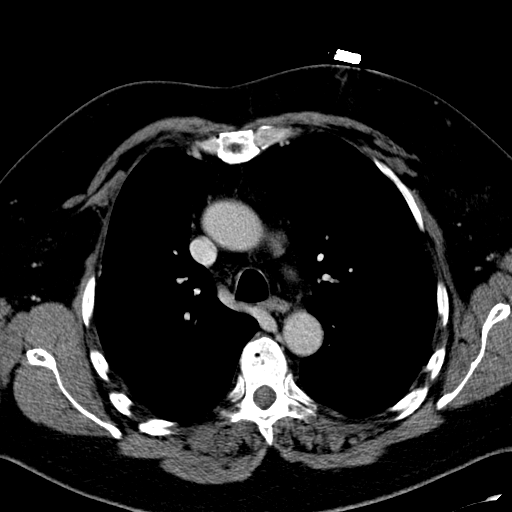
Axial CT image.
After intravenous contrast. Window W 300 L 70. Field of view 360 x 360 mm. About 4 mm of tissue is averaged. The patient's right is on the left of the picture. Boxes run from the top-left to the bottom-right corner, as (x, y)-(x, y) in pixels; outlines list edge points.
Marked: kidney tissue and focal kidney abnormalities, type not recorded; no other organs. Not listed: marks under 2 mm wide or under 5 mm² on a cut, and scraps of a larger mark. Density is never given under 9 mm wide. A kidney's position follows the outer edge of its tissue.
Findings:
No kidney is on this slice, which lies roughly 18 cm above the level of the kidneys.